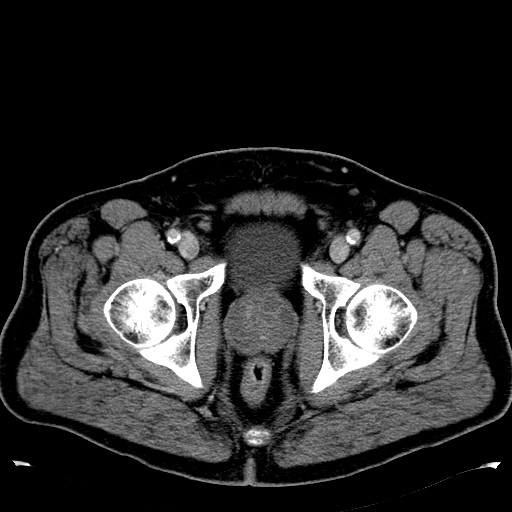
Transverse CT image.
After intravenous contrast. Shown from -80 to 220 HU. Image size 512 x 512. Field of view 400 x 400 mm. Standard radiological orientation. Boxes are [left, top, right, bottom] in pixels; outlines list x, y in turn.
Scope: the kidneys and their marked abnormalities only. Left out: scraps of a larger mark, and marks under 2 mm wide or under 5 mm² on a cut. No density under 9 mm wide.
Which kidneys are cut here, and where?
This slice is about 18 cm below the level of the kidneys and shows no kidney.
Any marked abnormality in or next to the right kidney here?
No.
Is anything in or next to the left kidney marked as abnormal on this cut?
No.